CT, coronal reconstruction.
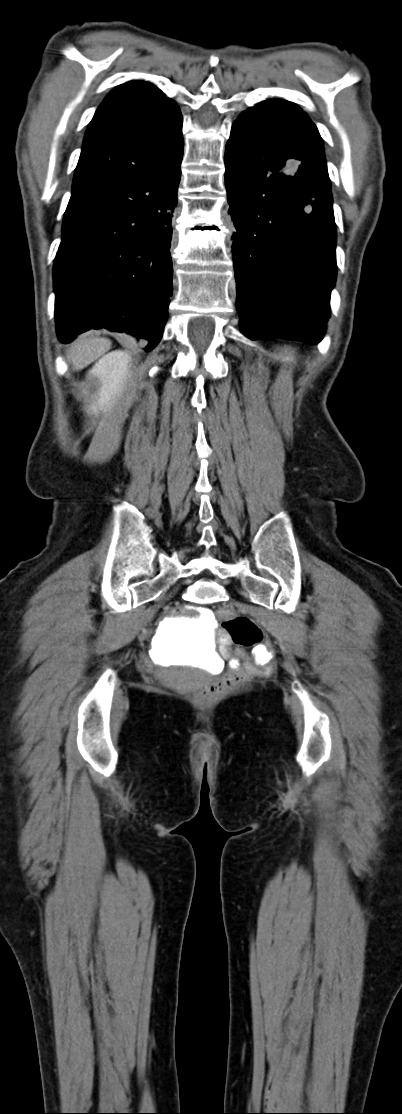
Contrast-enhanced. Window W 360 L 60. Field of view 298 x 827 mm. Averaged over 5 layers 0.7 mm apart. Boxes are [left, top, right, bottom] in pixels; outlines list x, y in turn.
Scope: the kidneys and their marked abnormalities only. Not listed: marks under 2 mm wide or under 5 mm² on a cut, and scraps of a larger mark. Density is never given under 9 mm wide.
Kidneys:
Right kidney tissue: outline [121, 350, 127, 350, 131, 352, 133, 356, 135, 367, 133, 370, 131, 381, 122, 391, 117, 401, 107, 410, 102, 417, 87, 415, 84, 409, 83, 401, 96, 400, 101, 392, 102, 384, 100, 379, 97, 376, 93, 375, 90, 372, 90, 369, 98, 360, 104, 356]. Left kidney [277, 346, 297, 359].
The right kidney has an abnormality of 23 x 21 mm, lateral middle third, at [73, 372, 103, 401]; attenuation near 55 HU, darker than the nearby kidney tissue (about 130 HU).
No focal abnormality is marked in the left kidney on this image.